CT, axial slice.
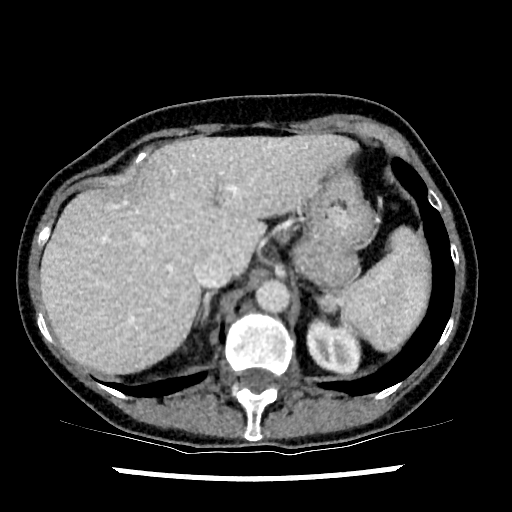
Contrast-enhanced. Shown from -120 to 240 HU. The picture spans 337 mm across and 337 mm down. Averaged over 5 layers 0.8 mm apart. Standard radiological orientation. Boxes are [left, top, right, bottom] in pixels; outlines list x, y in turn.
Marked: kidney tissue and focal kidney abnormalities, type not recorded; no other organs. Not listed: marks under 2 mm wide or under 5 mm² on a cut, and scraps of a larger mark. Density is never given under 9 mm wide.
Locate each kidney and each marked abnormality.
The right kidney ends at about this level. Left kidney tissue: [306, 319, 364, 376], cut through its upper third.
The left kidney shows no marked abnormality here.